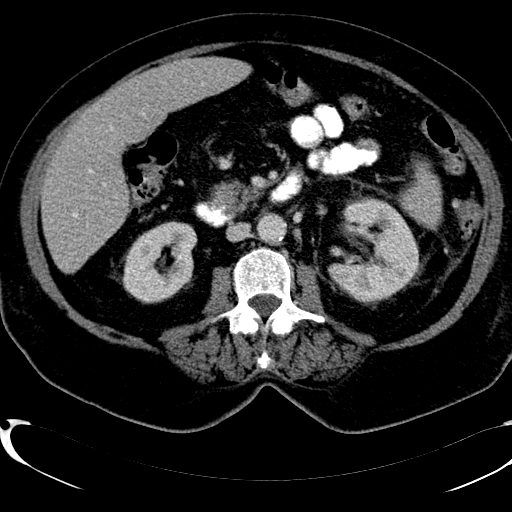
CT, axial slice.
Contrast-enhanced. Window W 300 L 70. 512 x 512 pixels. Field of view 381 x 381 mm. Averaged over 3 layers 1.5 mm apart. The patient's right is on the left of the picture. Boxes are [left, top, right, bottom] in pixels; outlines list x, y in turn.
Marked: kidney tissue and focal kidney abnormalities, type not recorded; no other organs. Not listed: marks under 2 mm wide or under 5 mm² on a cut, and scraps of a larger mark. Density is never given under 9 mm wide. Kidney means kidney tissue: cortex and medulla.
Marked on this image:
Right kidney tissue: [122, 220, 199, 304]. Left kidney tissue: [326, 198, 421, 304].
No focal abnormality is recorded in either kidney on this cut.